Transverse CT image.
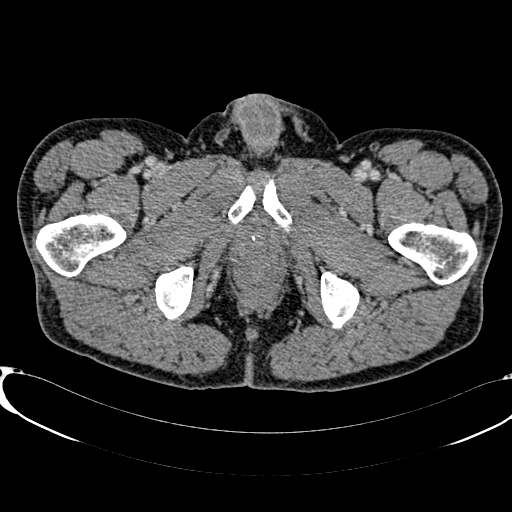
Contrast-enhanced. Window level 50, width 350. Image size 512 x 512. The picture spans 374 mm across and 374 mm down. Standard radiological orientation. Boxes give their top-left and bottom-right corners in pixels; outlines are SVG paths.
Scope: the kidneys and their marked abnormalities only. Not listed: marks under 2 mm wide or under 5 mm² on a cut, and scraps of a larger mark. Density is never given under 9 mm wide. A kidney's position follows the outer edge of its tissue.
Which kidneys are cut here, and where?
The slice lies below the level of the kidneys, by roughly 23 cm; no kidney tissue is cut.
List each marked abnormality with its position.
None.